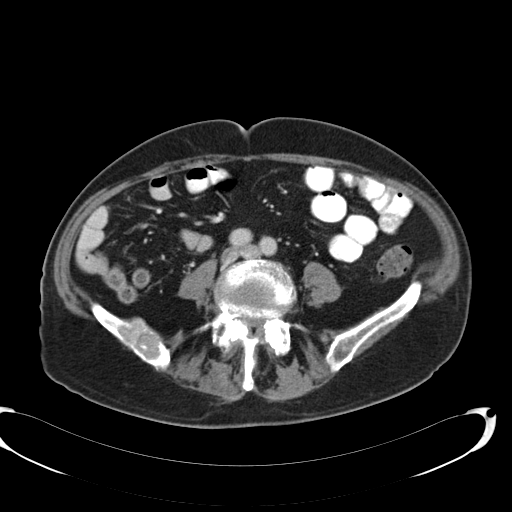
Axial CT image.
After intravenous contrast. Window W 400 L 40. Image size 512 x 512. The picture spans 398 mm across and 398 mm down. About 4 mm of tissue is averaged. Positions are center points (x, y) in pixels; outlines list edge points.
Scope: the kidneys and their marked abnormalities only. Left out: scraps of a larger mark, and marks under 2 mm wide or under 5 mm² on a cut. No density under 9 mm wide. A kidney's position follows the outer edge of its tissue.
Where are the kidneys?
The slice lies below the level of the kidneys, by about 5 cm; no kidney tissue is cut.
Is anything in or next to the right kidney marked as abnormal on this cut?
No.
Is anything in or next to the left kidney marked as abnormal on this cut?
No.